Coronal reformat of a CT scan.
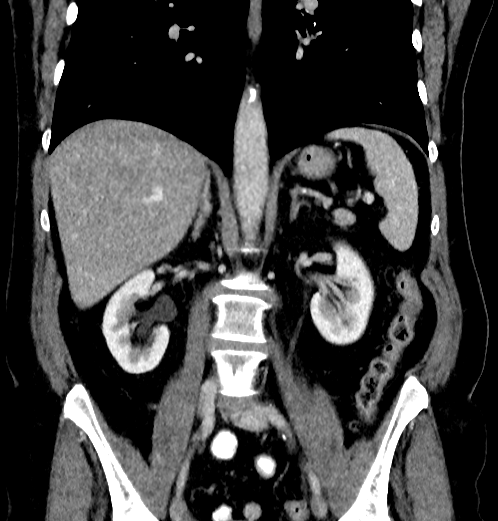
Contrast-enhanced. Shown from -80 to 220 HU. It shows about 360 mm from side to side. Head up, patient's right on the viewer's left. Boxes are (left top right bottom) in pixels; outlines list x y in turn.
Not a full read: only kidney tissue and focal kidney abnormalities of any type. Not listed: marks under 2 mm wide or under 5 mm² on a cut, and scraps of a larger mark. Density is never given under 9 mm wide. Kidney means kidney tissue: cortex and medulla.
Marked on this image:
Right kidney tissue: outline (144 271 150 271 152 273 150 287 146 294 135 304 128 317 128 323 131 329 132 342 134 344 146 344 154 338 156 329 162 326 168 330 169 341 156 367 143 374 131 374 124 369 109 350 106 337 103 333 103 320 109 301 126 283). Left kidney tissue: outline (337 245 344 245 349 247 359 257 365 266 374 290 369 319 364 331 355 341 344 344 335 344 330 342 319 331 311 315 311 301 316 293 337 294 338 297 334 300 334 301 337 306 340 302 339 297 341 296 346 287 347 284 335 277 338 269 336 253).
No abnormality is recorded in either kidney on this cut.